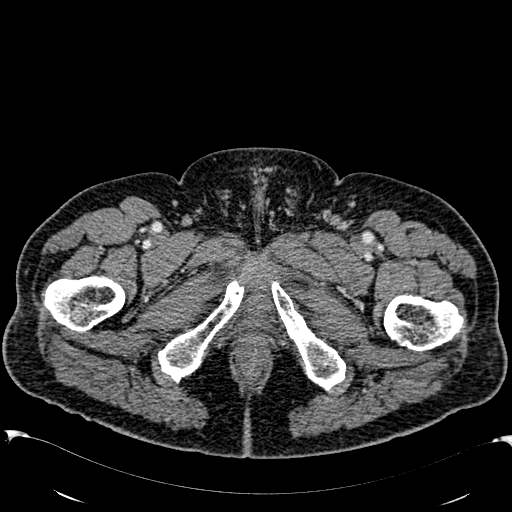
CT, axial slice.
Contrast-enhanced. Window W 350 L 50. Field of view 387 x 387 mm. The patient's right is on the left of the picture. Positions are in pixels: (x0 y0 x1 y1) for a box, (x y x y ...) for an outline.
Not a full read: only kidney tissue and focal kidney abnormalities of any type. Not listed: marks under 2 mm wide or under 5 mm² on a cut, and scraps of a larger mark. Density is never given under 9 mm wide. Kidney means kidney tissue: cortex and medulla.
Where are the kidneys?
The slice lies below the level of the kidneys, by about 23 cm; no kidney tissue is cut.
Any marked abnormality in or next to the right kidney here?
No.
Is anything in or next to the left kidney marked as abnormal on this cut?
No.